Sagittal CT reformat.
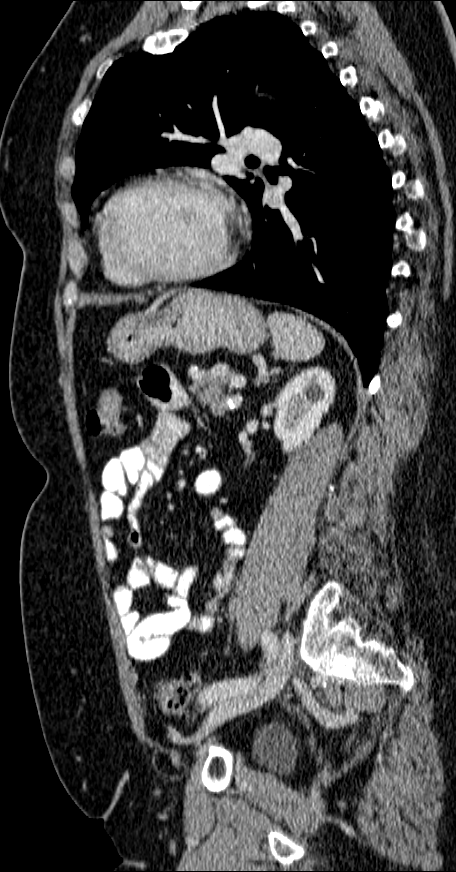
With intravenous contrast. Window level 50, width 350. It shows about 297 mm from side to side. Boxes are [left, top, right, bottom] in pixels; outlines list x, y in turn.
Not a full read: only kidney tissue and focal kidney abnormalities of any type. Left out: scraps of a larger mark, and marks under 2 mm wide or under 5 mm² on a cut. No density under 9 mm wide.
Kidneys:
The left renal parenchyma is at [273, 365, 337, 454].
[{"finding": "abnormality", "kidney": "left", "site": "upper third", "size": "15 by 14 mm", "density": "mean about 20 HU, lower than the kidney tissue beside it (about 130 HU)", "location": "[302, 380, 326, 405]"}]